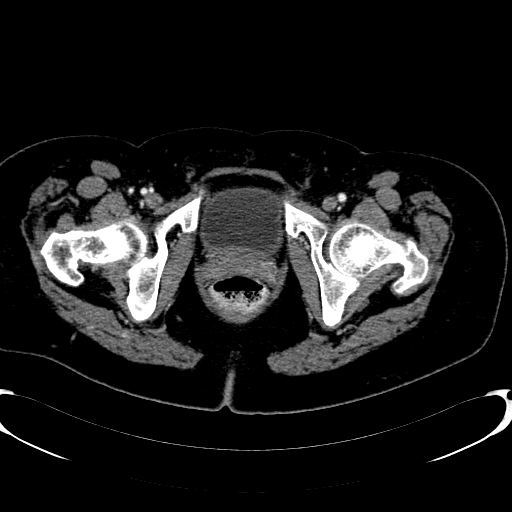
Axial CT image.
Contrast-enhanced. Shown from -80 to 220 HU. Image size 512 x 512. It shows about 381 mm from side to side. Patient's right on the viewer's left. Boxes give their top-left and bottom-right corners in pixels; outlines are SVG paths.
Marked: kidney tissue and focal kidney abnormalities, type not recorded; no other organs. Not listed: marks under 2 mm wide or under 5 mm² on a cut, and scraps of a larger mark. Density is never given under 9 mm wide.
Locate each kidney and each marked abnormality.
No kidney is on this slice, which lies roughly 18 cm below the level of the kidneys.